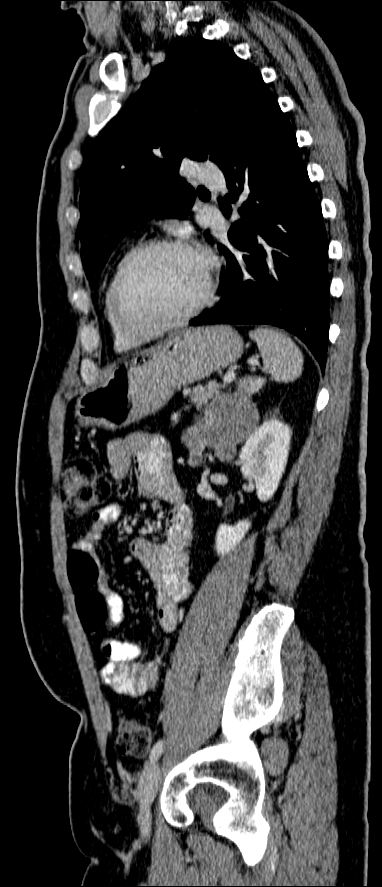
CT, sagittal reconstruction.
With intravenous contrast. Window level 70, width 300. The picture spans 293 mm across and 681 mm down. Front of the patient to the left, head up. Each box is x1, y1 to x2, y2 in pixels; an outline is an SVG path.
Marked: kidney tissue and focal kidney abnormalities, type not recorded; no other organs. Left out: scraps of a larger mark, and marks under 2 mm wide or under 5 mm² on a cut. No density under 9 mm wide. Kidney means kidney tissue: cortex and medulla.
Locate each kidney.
Left kidney tissue: in two parts, outline M240 520H248L250 522L247 532L239 540L238 543L233 549H231L225 553H220L216 547V537L220 526L222 524H225L227 526H232Z and outline M274 418L282 420L290 428L291 440L289 455L287 457L285 470L274 494L268 500H260L256 494L255 484L249 481L242 473V469L239 465V455L244 444L251 434L266 420H272Z.
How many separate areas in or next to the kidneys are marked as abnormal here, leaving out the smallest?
None.
No focal abnormality is marked in the left kidney on this image.